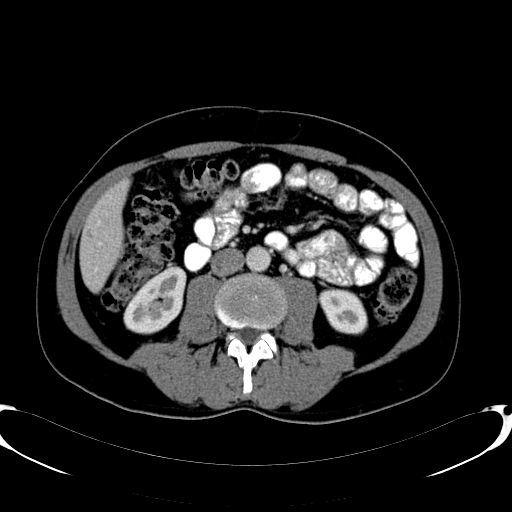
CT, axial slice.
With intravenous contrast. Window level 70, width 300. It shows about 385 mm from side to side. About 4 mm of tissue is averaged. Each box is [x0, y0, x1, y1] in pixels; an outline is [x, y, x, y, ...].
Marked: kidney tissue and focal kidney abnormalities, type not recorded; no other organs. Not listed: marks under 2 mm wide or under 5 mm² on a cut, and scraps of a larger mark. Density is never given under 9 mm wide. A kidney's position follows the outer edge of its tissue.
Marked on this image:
Right kidney tissue: outline [172, 267, 181, 268, 186, 274, 186, 286, 183, 293, 183, 304, 178, 316, 164, 328, 153, 333, 139, 334, 129, 330, 126, 324, 124, 324, 124, 313, 126, 312, 126, 307, 128, 304, 140, 289, 150, 280], cut through its lower pole. Left kidney tissue: outline [328, 290, 349, 292, 360, 301, 369, 318, 369, 324, 362, 333, 358, 335, 344, 333, 337, 330, 331, 324, 319, 300, 319, 297, 321, 297, 321, 293], at the level of its lower pole.
No focal abnormality is marked in either kidney on this image.